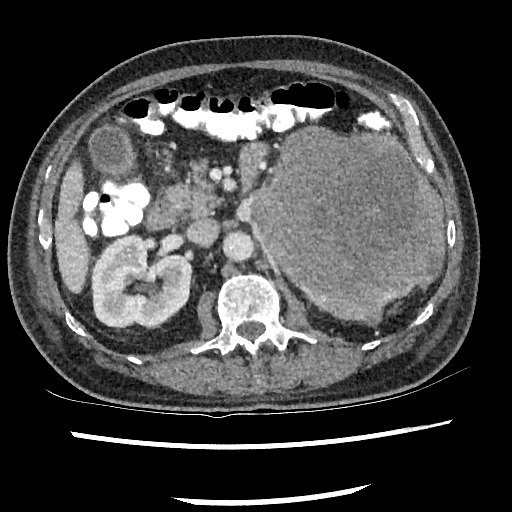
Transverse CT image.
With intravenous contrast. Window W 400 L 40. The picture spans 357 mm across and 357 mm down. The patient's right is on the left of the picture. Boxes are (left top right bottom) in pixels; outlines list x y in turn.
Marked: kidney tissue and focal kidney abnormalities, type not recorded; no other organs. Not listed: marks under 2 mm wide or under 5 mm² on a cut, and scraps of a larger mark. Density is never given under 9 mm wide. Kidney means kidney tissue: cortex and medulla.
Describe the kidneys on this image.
Right kidney tissue: outline (132 235 141 238 145 242 146 264 148 265 148 271 146 272 145 277 139 278 138 280 134 280 126 289 126 293 130 297 142 295 147 300 150 300 153 295 157 294 162 289 163 279 159 277 158 264 166 257 174 255 179 255 180 257 187 257 192 267 191 293 189 294 188 300 186 301 184 307 174 316 170 317 168 320 164 321 162 324 156 327 146 327 142 326 141 324 133 324 129 327 116 328 102 323 96 317 95 305 93 304 93 270 95 269 96 262 98 261 103 251 112 242 122 240 126 237 131 237). On the left, this cut meets only the abnormality; it joins the kidney tissue on other slices.
- 145 by 127 mm abnormality of the left kidney, outline (309 127 322 127 332 132 336 136 353 136 361 134 392 135 387 138 404 147 409 152 421 177 433 188 436 193 437 192 439 198 440 195 443 216 443 235 445 237 445 254 442 269 441 271 439 271 438 277 430 283 413 289 409 294 404 295 402 297 403 298 394 298 387 303 381 310 381 319 378 323 371 324 363 322 346 321 336 317 322 307 314 304 283 274 280 263 266 245 257 229 253 206 259 191 265 183 265 178 268 171 280 155 283 143 299 130); about 50 HU inside.
The right kidney shows no marked abnormality here.